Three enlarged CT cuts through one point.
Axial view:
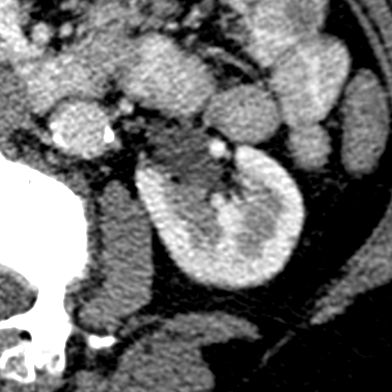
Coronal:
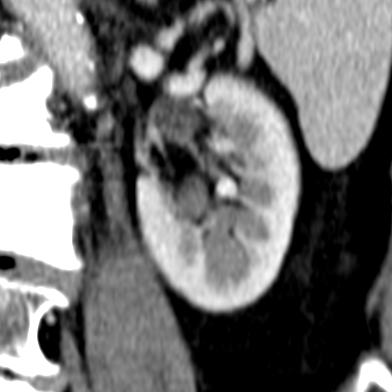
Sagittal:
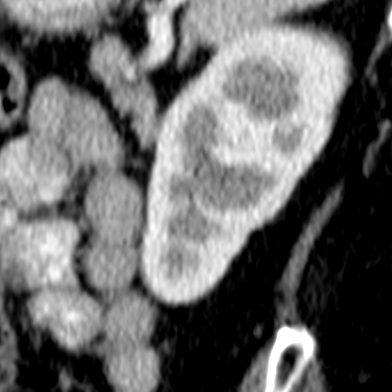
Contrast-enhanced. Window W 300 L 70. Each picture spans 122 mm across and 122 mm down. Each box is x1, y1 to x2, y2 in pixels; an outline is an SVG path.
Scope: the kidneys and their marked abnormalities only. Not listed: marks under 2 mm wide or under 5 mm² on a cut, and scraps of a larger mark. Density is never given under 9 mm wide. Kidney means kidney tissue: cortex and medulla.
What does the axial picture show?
The left renal parenchyma is at x1=132 y1=144 x2=307 y2=289.
The left kidney shows no marked focal lesion here.
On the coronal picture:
Left kidney x1=133 y1=73 x2=305 y2=315.
No focal abnormality is marked in the left kidney on this image.
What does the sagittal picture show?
Left kidney x1=136 y1=20 x2=354 y2=311.
No focal lesion is recorded in the left kidney on this cut.